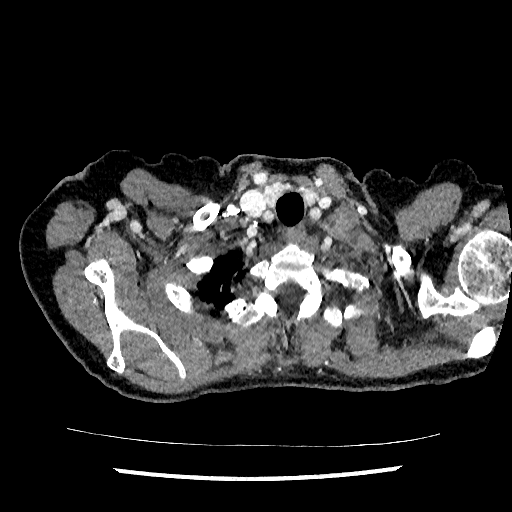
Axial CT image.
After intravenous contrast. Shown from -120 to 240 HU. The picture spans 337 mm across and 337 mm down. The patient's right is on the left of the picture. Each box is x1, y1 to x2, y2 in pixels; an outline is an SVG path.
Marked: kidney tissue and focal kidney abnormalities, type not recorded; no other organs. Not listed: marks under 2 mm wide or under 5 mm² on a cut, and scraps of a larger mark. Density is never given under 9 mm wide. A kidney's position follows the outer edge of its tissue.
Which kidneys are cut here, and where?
This slice is roughly 27 cm above the level of the kidneys and shows no kidney.
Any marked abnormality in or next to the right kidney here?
No.
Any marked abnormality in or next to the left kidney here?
No.